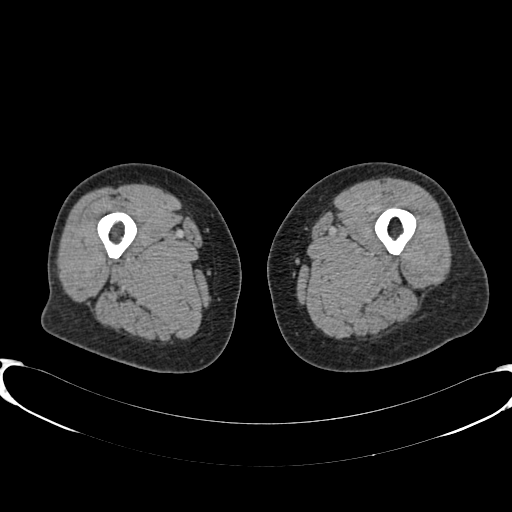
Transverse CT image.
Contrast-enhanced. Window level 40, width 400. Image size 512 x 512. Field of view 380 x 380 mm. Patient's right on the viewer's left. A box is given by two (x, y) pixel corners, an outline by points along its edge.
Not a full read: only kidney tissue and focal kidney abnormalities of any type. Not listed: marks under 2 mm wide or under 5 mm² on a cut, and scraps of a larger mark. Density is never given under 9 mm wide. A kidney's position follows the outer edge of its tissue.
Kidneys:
No kidney is on this slice, which lies roughly 32 cm below the level of the kidneys.